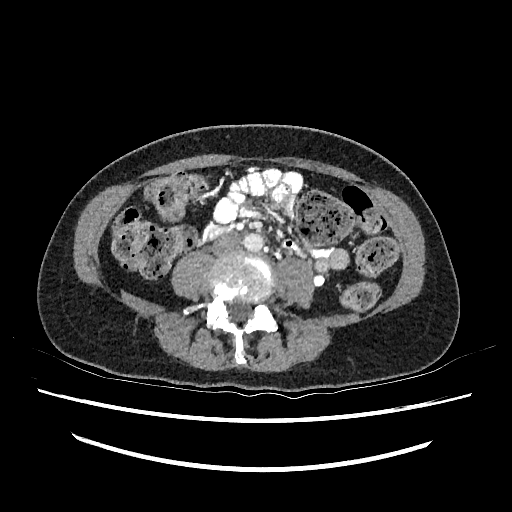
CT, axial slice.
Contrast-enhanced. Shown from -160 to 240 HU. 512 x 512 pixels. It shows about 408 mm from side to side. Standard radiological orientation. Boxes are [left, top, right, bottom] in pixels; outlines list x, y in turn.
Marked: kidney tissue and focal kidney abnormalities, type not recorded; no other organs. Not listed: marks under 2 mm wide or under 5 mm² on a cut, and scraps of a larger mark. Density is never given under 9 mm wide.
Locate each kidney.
The slice lies below the level of the kidneys, by less than 3 cm; no kidney tissue is cut.
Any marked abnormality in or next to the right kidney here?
No.
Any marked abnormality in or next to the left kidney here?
No.